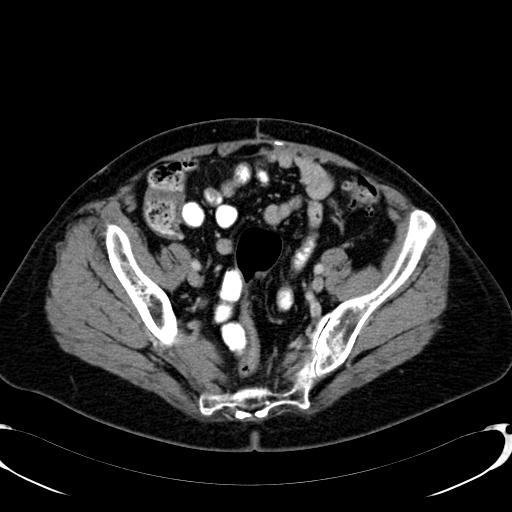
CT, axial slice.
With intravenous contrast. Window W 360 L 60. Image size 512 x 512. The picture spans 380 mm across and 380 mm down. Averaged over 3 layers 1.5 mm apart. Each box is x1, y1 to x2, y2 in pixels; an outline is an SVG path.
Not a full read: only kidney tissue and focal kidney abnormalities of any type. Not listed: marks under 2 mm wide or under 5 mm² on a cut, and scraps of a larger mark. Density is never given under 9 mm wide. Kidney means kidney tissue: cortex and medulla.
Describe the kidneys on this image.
No kidney is on this slice, which lies about 9 cm below the level of the kidneys.